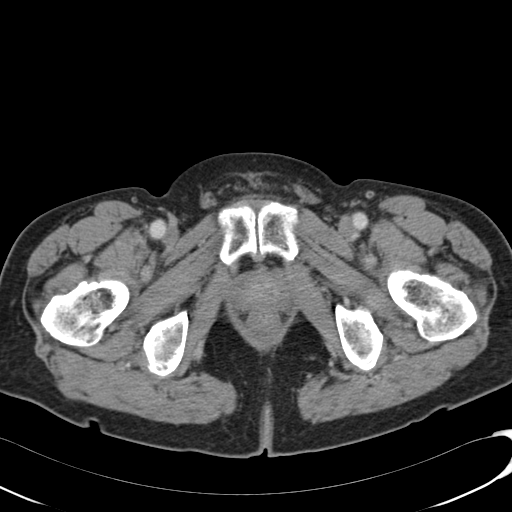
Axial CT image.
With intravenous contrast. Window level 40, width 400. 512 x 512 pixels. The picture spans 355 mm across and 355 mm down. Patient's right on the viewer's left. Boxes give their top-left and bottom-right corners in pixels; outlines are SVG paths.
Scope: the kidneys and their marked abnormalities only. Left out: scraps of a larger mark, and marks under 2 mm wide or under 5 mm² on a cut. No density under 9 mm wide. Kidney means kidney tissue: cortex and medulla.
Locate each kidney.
No kidney is on this slice, which lies about 19 cm below the level of the kidneys.
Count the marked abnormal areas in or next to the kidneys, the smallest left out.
None.